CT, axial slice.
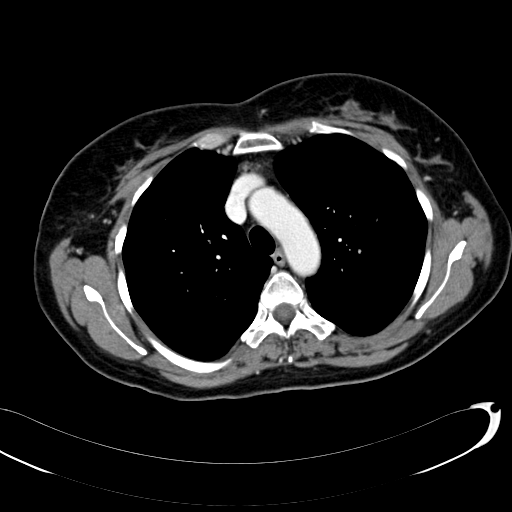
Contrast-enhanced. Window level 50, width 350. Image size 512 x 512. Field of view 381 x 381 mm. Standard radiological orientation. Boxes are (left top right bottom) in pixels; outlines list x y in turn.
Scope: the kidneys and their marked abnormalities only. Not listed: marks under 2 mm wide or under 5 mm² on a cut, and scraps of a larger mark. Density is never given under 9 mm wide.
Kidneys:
No kidney is on this slice, which lies roughly 20 cm above the level of the kidneys.